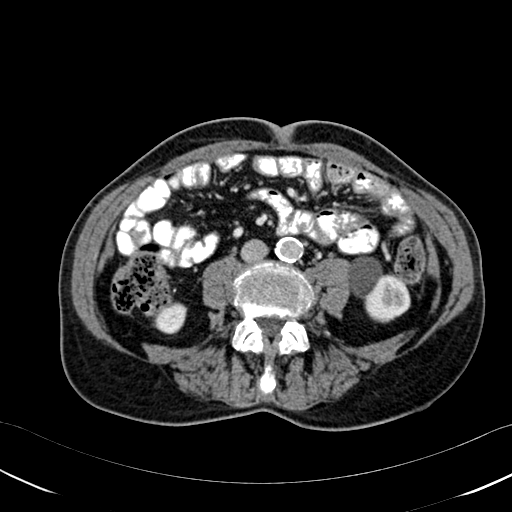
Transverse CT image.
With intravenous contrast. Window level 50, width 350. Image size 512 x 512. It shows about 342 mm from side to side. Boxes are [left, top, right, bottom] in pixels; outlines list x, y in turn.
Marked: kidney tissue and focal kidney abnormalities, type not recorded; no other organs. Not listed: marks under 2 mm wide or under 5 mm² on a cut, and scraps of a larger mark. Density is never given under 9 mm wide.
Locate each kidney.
Right kidney tissue: outline [171, 302, 183, 302, 186, 305, 187, 307, 186, 322, 184, 323, 183, 328, 180, 331, 175, 332, 174, 334, 166, 334, 165, 332, 157, 329, 156, 326, 154, 325, 154, 313, 157, 310, 159, 310, 160, 308, 164, 307, 165, 305, 170, 304], cut through its lower pole. Left kidney tissue: outline [382, 274, 394, 275, 395, 277, 400, 278, 406, 284, 407, 289, 409, 290, 409, 294, 411, 295, 411, 306, 409, 310, 406, 313, 402, 314, 401, 316, 393, 319, 391, 322, 376, 322, 368, 316, 364, 307, 364, 298, 373, 291, 375, 285]; the slice crosses its lower pole.
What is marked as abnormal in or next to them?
2.9 x 2.3 cm focal lesion of the left kidney, anteromedial part, outline [360, 257, 373, 257, 377, 259, 380, 262, 382, 276, 375, 286, 373, 292, 367, 297, 358, 299, 350, 291, 347, 283, 347, 272, 351, 262, 354, 259]; mean about 10 HU, near water density, darker than the nearby kidney tissue (about 150 HU).
No focal lesion is recorded in the right kidney on this cut.